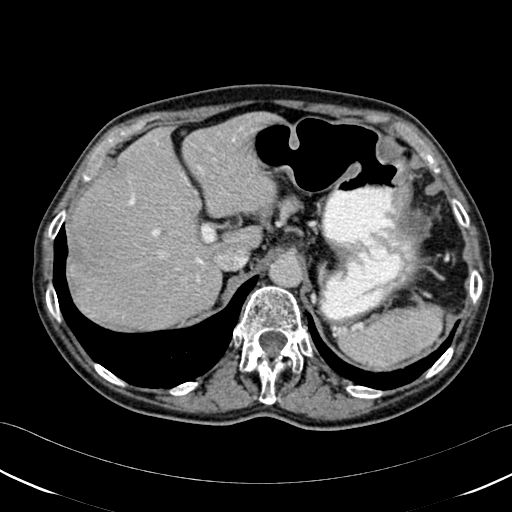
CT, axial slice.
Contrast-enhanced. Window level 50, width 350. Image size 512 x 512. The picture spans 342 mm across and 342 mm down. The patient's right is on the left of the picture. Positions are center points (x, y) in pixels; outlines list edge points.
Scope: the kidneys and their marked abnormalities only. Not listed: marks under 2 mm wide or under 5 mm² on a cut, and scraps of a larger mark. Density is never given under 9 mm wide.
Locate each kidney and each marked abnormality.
The slice lies above the level of the kidneys, by less than 3 cm; no kidney tissue is cut.